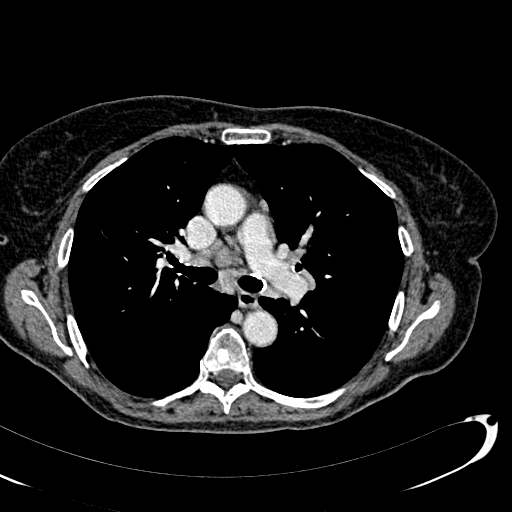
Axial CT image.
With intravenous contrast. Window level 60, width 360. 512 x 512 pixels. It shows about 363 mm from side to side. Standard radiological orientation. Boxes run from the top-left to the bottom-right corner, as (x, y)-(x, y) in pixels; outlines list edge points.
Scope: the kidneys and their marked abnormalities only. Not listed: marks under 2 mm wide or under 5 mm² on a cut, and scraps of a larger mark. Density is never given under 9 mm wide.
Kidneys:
The slice lies above the level of the kidneys, by roughly 15 cm; no kidney tissue is cut.